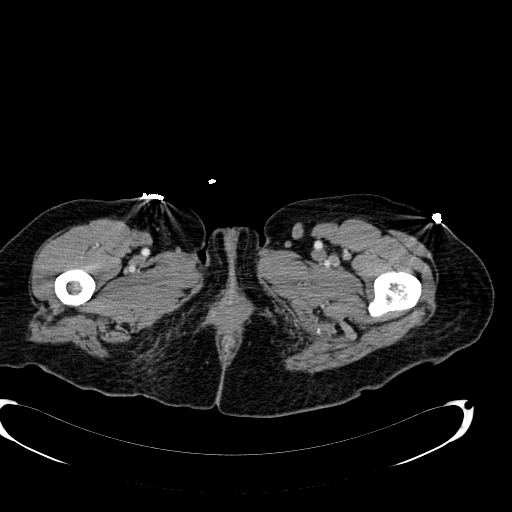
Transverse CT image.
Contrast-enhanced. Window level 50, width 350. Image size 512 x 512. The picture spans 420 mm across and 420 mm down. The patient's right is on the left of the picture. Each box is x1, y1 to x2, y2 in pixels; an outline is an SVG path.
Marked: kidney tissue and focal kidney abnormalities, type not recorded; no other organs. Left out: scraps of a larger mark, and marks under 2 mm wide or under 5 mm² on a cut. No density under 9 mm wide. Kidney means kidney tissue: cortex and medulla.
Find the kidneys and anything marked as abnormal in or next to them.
This slice is about 26 cm below the level of the kidneys and shows no kidney.